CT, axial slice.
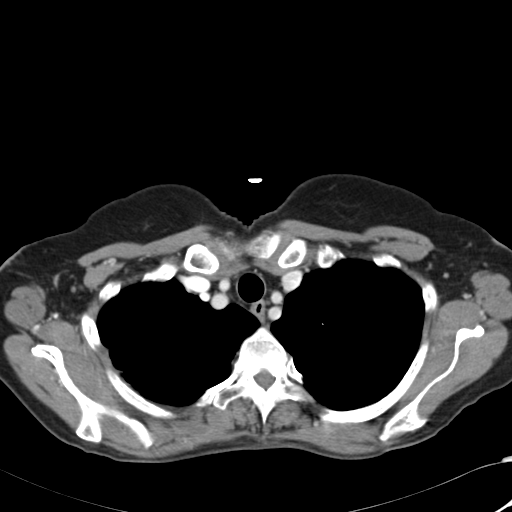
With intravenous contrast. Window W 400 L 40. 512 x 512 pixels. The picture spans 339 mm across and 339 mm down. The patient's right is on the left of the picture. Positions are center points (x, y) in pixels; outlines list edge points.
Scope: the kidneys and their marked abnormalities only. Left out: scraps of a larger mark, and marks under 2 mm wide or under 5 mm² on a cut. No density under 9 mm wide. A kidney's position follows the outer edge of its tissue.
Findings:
No kidney is on this slice, which lies roughly 24 cm above the level of the kidney.